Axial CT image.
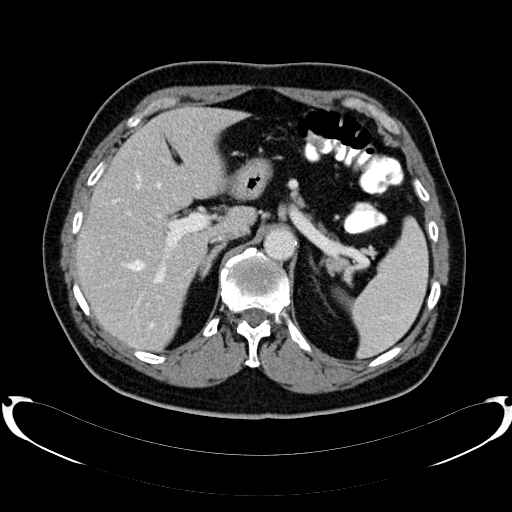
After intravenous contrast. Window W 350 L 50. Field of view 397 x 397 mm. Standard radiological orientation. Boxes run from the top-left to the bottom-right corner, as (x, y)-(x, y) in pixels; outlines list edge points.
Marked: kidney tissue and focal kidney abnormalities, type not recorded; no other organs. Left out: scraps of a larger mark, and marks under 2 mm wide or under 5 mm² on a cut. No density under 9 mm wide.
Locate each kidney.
The slice lies above the level of the kidneys, by less than 3 cm; no kidney tissue is cut.
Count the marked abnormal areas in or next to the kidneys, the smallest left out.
None.